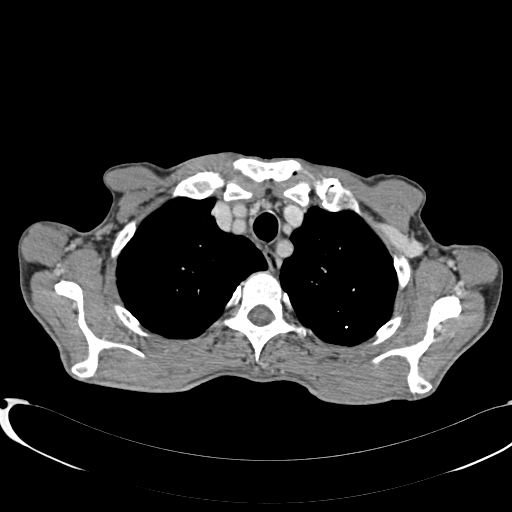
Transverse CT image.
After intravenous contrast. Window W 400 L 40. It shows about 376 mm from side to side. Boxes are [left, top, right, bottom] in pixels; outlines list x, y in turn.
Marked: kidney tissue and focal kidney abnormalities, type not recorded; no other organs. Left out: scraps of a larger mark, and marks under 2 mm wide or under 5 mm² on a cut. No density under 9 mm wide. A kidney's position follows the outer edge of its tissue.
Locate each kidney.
This slice is roughly 22 cm above the level of the kidneys and shows no kidney.
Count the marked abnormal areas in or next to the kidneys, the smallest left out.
None.